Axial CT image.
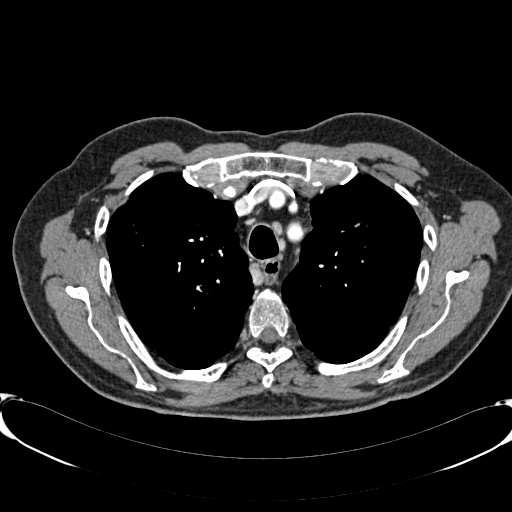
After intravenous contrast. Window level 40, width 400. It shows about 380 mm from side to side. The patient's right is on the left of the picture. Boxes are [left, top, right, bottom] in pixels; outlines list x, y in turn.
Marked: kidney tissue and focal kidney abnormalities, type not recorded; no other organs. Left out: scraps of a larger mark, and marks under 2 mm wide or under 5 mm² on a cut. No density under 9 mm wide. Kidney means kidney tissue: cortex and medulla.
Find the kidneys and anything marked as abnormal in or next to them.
No kidney is on this slice, which lies about 24 cm above the level of the kidneys.